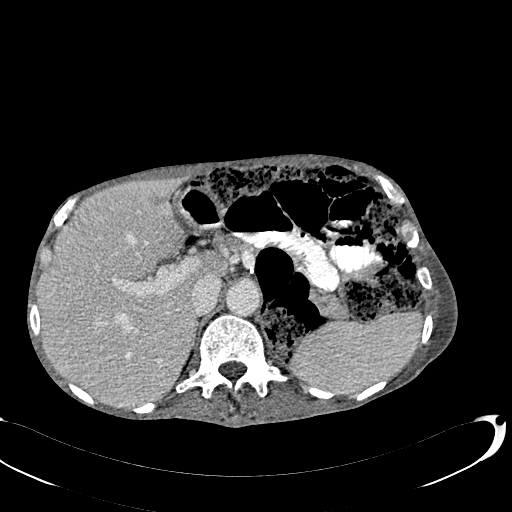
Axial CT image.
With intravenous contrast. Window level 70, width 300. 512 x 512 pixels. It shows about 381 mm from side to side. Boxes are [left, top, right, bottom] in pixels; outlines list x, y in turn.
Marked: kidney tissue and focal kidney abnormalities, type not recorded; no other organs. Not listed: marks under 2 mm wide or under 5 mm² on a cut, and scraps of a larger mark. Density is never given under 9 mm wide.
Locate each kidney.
This slice is about 3 cm above the level of the kidney and shows no kidney.
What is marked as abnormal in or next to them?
None.